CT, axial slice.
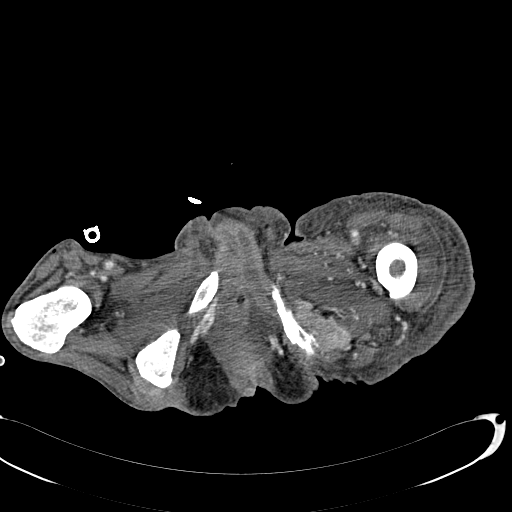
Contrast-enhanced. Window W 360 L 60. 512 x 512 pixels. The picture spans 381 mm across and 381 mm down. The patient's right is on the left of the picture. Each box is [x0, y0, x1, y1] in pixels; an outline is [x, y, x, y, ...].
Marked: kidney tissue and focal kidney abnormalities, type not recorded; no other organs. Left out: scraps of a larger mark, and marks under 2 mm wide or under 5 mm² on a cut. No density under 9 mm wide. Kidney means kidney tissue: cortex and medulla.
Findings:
This slice is roughly 18 cm below the level of the kidney and shows no kidney.